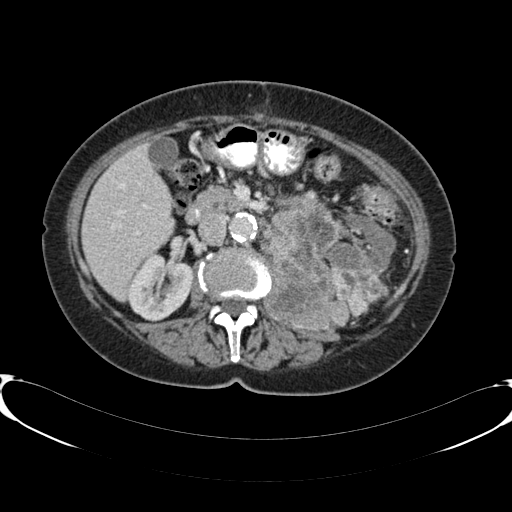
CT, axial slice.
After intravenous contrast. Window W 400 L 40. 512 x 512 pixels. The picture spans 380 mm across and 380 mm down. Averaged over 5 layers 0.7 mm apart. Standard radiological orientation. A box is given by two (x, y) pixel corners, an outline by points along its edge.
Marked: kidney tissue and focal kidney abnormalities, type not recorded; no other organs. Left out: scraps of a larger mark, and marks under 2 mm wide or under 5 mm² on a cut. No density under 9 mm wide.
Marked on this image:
Right kidney (126, 253)-(196, 323); the slice crosses its upper pole. There is no left kidney.
No focal abnormality is marked in the right kidney on this image.